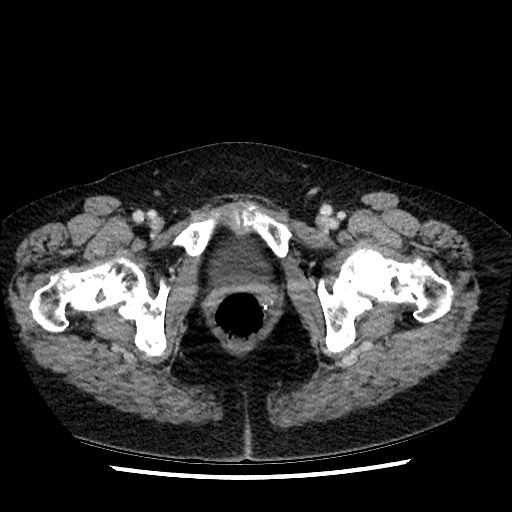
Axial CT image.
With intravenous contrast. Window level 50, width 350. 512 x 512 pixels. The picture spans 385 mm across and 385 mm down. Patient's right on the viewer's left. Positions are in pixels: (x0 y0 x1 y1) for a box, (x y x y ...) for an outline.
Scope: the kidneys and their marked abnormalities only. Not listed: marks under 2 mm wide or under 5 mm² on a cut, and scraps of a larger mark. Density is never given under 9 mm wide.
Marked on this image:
This slice is roughly 20 cm below the level of the kidneys and shows no kidney.